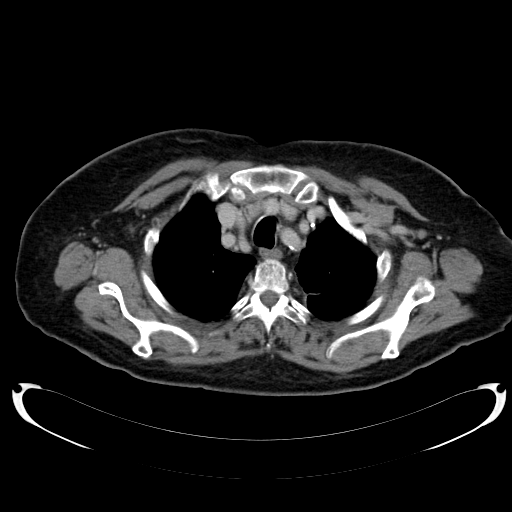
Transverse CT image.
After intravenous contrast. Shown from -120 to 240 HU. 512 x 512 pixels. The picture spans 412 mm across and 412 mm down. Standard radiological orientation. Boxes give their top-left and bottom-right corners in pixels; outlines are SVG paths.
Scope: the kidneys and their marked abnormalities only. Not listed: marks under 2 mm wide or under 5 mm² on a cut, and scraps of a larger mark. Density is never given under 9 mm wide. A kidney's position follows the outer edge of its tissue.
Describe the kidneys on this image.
This slice is about 22 cm above the level of the kidneys and shows no kidney.